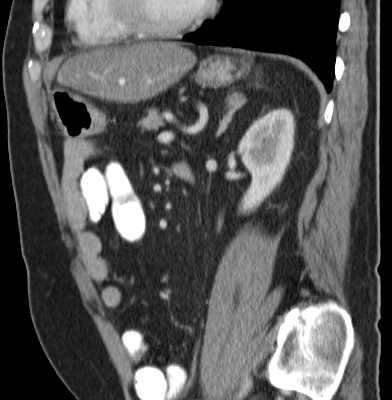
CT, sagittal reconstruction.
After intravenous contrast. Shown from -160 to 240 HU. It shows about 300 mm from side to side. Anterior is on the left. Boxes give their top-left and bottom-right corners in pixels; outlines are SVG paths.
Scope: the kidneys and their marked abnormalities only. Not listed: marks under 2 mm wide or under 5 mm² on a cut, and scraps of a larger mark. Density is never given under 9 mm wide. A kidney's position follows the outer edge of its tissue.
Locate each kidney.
Left kidney tissue: x1=236 y1=106 x2=297 y2=214.
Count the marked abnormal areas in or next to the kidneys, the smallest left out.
None.
No focal abnormality is marked in the left kidney on this image.